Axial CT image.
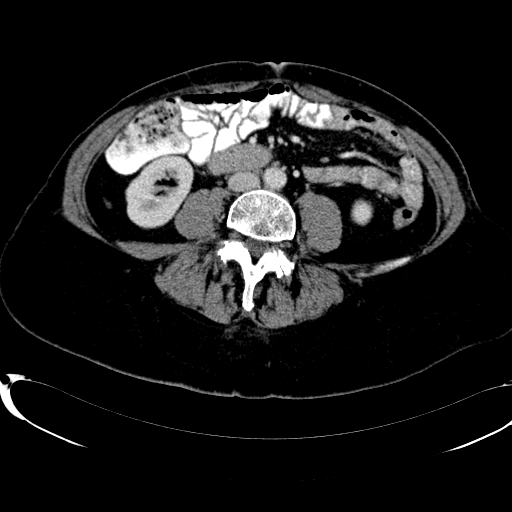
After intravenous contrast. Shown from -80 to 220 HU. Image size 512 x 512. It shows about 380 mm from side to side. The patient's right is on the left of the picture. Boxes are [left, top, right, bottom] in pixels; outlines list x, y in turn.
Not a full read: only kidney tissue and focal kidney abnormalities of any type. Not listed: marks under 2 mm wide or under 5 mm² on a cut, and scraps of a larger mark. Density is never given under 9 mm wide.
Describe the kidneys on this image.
The right renal parenchyma is at [125, 154, 195, 230]. Left kidney tissue: [351, 199, 374, 226], at the level of its lower pole.
No focal lesion is recorded in either kidney on this cut.